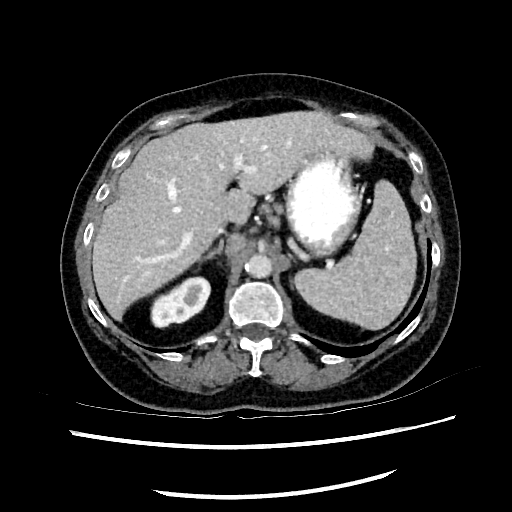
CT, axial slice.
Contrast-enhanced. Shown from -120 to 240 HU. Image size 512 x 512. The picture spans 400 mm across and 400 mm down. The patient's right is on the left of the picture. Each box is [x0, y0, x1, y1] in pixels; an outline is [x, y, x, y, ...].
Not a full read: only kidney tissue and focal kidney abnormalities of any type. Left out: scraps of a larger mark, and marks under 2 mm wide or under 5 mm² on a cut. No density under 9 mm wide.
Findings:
Right kidney [151, 275, 213, 329], cut through its upper pole. The left kidney is not seen on this cut.
No focal abnormality is recorded in the right kidney on this cut.